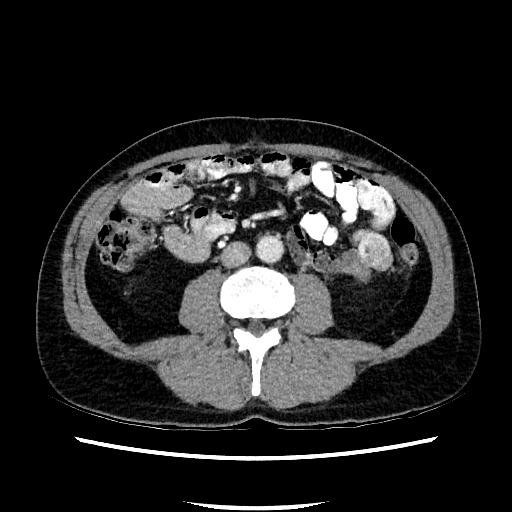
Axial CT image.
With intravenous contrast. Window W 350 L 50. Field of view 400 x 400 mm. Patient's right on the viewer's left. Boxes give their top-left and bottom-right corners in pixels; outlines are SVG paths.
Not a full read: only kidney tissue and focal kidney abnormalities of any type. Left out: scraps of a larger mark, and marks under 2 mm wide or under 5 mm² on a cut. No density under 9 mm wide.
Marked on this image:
No kidney is on this slice, which lies less than 3 cm below the level of the kidneys.